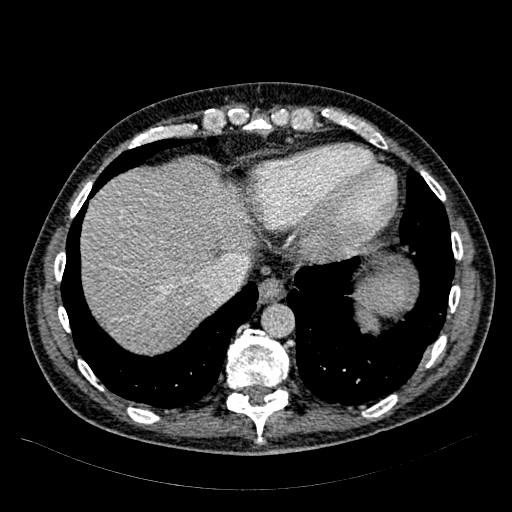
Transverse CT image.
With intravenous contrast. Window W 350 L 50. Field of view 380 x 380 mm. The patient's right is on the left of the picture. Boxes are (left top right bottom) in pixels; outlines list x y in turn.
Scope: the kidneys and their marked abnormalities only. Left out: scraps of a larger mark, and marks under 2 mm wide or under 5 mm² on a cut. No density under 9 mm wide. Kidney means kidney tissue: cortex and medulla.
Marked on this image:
No kidney is on this slice, which lies about 5 cm above the level of the kidneys.